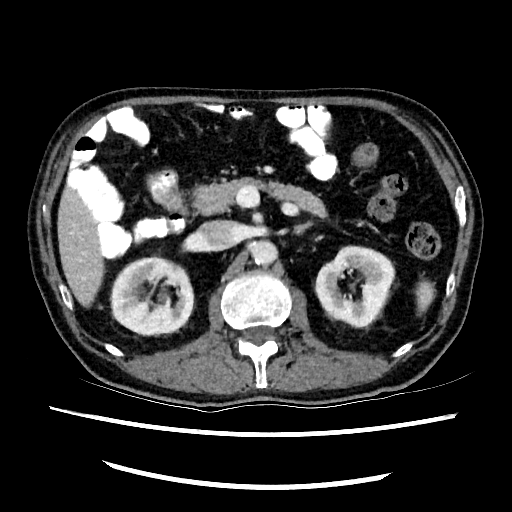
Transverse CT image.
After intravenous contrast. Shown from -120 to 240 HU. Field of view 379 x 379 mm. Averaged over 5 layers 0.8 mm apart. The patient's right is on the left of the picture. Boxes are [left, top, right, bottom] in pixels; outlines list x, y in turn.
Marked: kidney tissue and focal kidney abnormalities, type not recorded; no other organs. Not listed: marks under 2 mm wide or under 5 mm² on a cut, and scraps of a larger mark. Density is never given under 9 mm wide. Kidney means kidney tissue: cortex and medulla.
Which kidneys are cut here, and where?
Right kidney [110, 256, 196, 338]. Left kidney tissue: [314, 244, 396, 329].
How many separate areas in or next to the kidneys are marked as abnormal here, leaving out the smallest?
None.
No abnormality is recorded in either kidney on this cut.